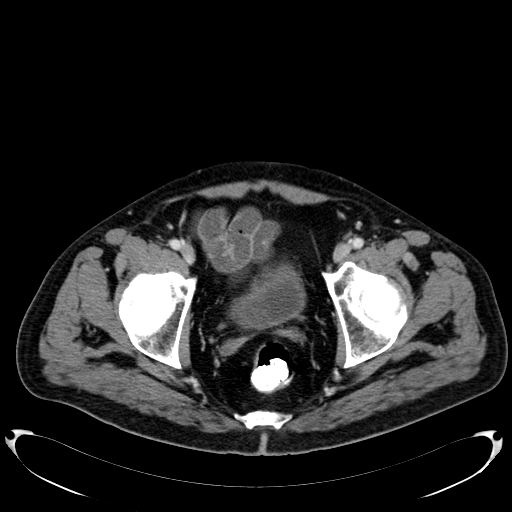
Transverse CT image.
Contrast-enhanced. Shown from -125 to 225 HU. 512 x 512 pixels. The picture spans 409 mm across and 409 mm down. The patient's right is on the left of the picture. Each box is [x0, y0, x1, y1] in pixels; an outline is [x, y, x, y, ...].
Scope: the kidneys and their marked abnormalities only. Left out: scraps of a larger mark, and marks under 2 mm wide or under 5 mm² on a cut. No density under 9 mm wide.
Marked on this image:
No kidney is on this slice, which lies about 16 cm below the level of the kidneys.